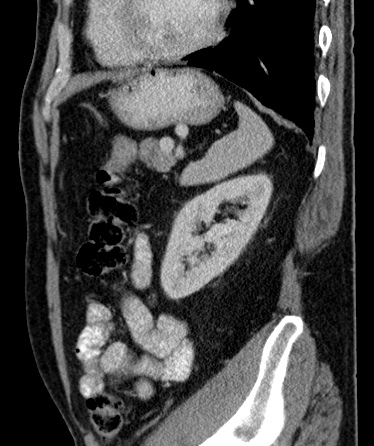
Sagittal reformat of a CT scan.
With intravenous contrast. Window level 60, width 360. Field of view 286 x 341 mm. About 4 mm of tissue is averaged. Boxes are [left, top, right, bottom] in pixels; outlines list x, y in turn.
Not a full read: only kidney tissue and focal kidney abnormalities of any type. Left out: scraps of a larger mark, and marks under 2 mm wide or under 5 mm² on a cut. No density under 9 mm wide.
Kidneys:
Left kidney [159, 171, 274, 302].